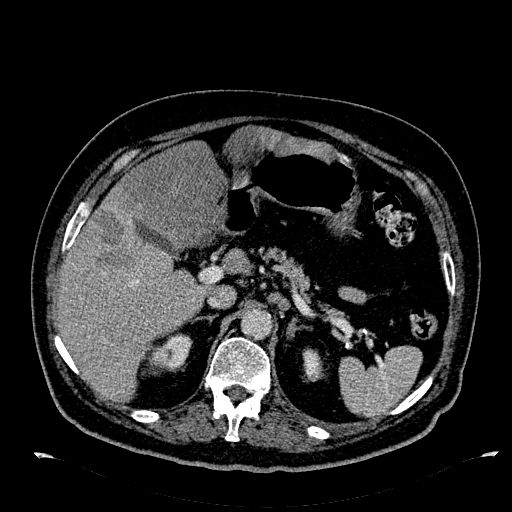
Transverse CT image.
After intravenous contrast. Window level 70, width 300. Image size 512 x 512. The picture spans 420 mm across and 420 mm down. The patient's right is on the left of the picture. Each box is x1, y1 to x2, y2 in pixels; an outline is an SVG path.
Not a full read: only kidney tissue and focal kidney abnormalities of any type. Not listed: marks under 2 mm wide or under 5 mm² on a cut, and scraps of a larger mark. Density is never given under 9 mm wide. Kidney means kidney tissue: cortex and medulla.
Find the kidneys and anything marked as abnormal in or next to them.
Right kidney tissue: outline M179 335L188 336L191 340V346L188 357L185 359L182 366L173 369L166 366H152L150 363V357L152 352L157 347L164 345L168 340H170L174 336Z, cut through its upper pole. Left kidney tissue: outline M306 349H312L318 352L319 356L321 357L324 377L319 378L317 380L308 379L305 372L304 358L302 357V352Z, cut through its upper pole.
- Abnormality of the right kidney, posterolateral part, 10 x 9 mm, at x1=139 y1=367 x2=152 y2=380; attenuation near -10 HU, near water density.
- Abnormality of the right kidney, 6 x 4 mm, at x1=166 y1=349 x2=174 y2=359.